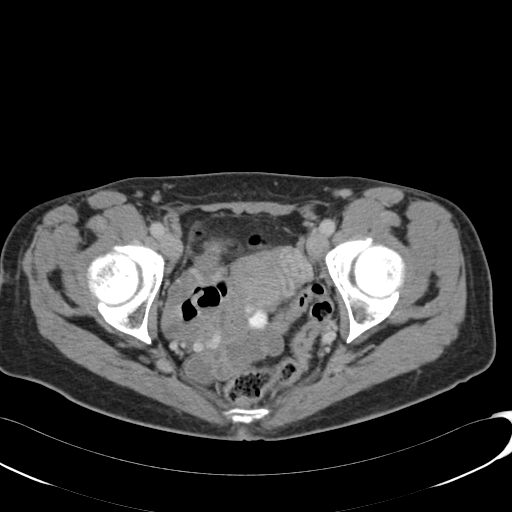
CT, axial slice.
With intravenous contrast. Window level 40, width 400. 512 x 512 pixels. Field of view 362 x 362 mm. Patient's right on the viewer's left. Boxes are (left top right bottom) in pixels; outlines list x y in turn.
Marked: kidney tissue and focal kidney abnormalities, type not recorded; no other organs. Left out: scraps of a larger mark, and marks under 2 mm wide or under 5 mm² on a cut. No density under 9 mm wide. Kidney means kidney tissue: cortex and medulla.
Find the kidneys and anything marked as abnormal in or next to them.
The slice lies below the level of the kidneys, by roughly 18 cm; no kidney tissue is cut.